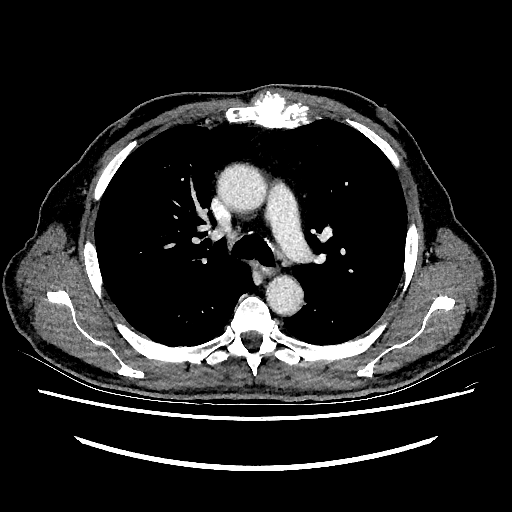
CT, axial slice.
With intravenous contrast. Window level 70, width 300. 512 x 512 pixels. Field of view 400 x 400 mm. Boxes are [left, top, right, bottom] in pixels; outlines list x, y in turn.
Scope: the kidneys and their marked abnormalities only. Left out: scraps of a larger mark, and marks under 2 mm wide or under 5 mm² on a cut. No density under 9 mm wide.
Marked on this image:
No kidney is on this slice, which lies about 15 cm above the level of the kidneys.